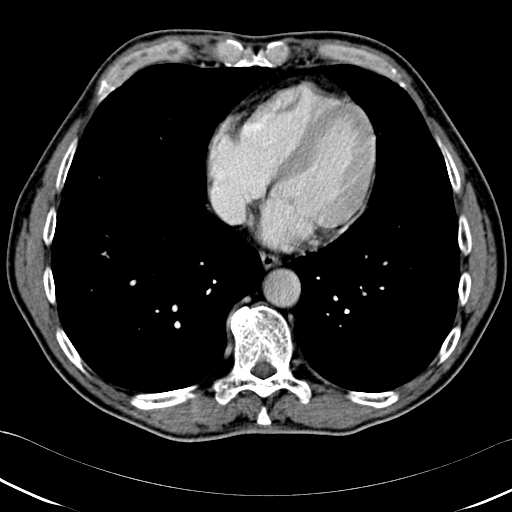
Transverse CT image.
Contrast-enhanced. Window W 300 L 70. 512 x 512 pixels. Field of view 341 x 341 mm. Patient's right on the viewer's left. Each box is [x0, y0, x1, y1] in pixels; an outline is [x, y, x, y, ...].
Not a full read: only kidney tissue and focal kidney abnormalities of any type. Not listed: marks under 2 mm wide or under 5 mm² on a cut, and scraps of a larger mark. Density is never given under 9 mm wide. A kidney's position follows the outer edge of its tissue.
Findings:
No kidney is on this slice, which lies about 6 cm above the level of the kidneys.